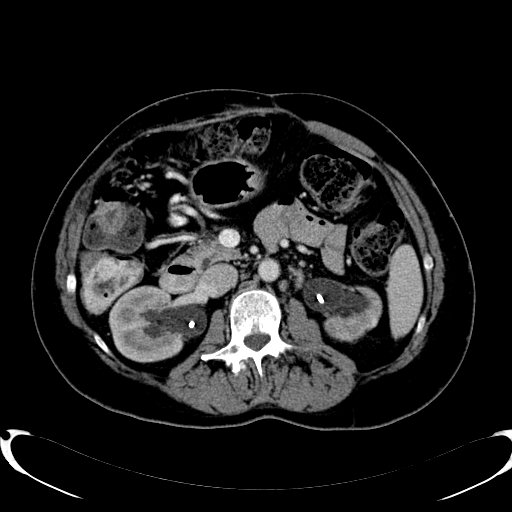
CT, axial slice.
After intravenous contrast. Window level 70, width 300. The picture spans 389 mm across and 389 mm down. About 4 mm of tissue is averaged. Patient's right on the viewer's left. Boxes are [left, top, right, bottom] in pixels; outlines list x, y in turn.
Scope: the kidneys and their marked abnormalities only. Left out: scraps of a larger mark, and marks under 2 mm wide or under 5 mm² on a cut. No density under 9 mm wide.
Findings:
Right kidney tissue: [108, 284, 186, 364], cut through its interpolar region. Left kidney [321, 285, 384, 343], at the level of its interpolar region.
No focal lesion is recorded in either kidney on this cut.